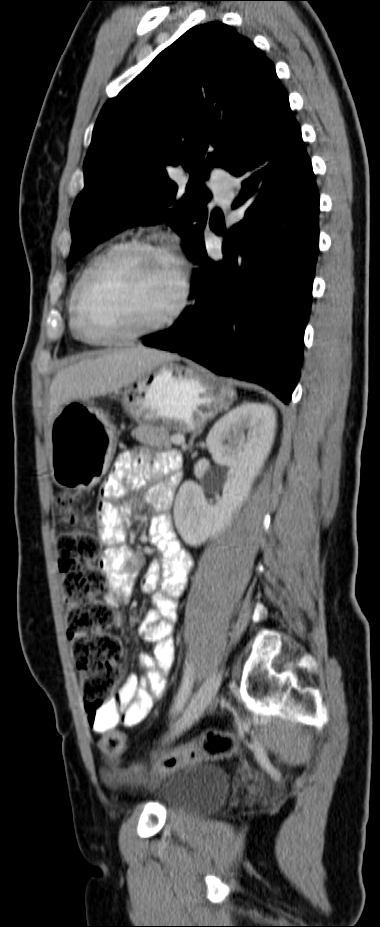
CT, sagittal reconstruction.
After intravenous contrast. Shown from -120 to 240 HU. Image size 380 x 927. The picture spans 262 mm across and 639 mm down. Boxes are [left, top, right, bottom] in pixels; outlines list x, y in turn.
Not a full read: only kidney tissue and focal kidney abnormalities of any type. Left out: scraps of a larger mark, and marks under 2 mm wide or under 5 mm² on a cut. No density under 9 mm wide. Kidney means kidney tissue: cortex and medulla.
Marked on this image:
Left kidney tissue: outline [250, 402, 270, 405, 274, 411, 277, 420, 275, 436, 270, 447, 268, 458, 254, 478, 248, 496, 244, 500, 243, 504, 235, 512, 224, 529, 209, 538, 202, 545, 192, 546, 180, 535, 174, 520, 174, 506, 178, 490, 186, 481, 194, 481, 199, 485, 211, 505, 214, 505, 217, 502, 223, 493, 227, 479, 229, 479, 234, 474, 234, 473, 227, 466, 215, 463, 214, 458, 207, 447, 207, 437, 215, 424, 227, 413].
- Left renal focal lesion, at [264, 400, 271, 405]; only its edge is cut here.